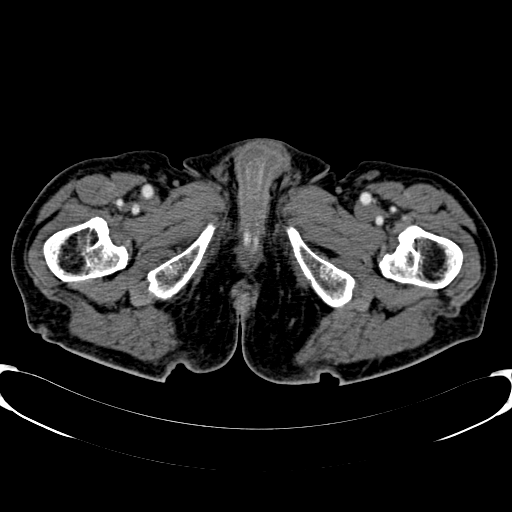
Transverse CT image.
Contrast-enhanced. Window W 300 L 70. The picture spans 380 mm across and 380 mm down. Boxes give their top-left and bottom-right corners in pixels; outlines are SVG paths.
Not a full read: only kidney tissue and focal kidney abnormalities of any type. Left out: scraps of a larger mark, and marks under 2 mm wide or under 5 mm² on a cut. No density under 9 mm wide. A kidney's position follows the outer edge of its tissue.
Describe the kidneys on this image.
This slice is about 26 cm below the level of the kidneys and shows no kidney.